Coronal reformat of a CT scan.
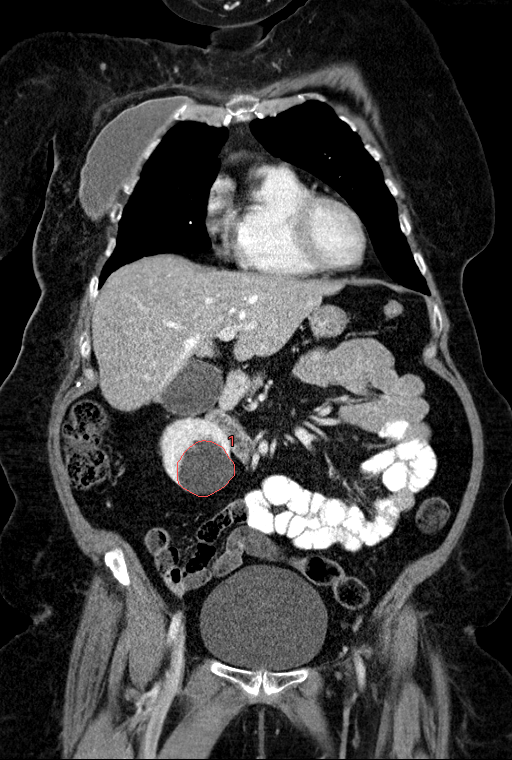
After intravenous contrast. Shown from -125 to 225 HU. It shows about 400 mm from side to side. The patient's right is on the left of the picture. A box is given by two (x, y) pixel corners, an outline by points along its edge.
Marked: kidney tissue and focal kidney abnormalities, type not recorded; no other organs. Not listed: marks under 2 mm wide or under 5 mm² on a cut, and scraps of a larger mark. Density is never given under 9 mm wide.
Right kidney tissue: outline (183, 419) (201, 419) (212, 422) (228, 438) (230, 443) (230, 454) (232, 461) (227, 458) (221, 448) (210, 443) (199, 443) (191, 448) (179, 463) (179, 484) (168, 475) (162, 454) (161, 442) (167, 429). No left kidney on this image.
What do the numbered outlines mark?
1. The right kidney has an abnormality of 44 by 41 mm, medial part, about 10 HU inside, near water density.